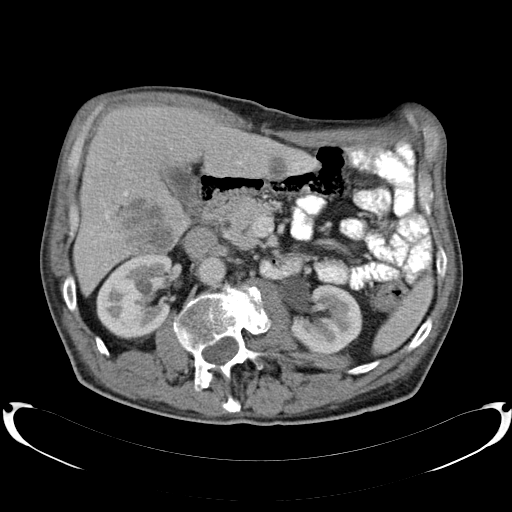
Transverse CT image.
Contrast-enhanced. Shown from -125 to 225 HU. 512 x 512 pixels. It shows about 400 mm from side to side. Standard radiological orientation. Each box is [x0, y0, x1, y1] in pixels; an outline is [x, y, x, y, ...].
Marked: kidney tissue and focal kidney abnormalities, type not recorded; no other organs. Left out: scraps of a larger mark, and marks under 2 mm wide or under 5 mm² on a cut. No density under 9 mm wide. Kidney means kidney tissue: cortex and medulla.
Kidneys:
Right kidney tissue: outline [146, 255, 164, 255, 170, 260, 170, 268, 164, 275, 164, 279, 162, 280, 163, 283, 153, 293, 154, 297, 147, 304, 148, 306, 155, 306, 161, 298, 165, 297, 165, 301, 169, 303, 170, 306, 169, 315, 159, 328, 157, 328, 154, 332, 150, 334, 132, 339, 119, 337, 101, 323, 100, 318, 97, 315, 97, 296, 102, 285, 119, 266, 133, 259, 134, 257], cut through its mid portion. Left kidney tissue: outline [320, 285, 334, 285, 335, 287, 343, 289, 344, 291, 351, 294, 355, 298, 358, 305, 360, 306, 362, 319, 360, 334, 346, 348, 341, 349, 339, 352, 335, 353, 317, 353, 311, 351, 293, 333, 292, 324, 294, 319, 296, 319, 297, 317, 303, 317, 304, 319, 310, 321, 311, 323, 313, 323, 314, 321, 323, 319, 324, 317, 328, 317, 330, 315, 330, 313, 327, 310, 322, 311, 318, 307, 315, 307, 314, 299, 312, 298, 312, 292].
No focal abnormality is marked in either kidney on this image.